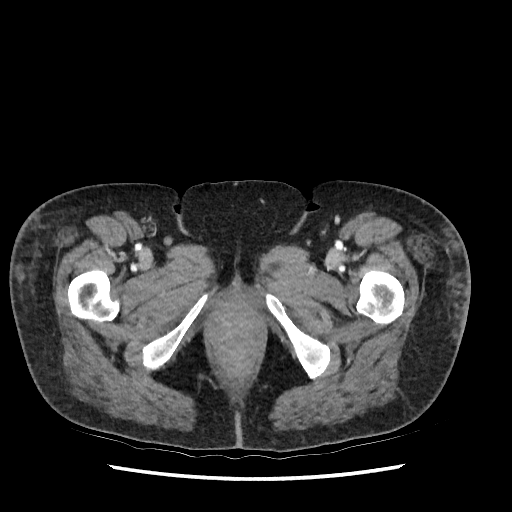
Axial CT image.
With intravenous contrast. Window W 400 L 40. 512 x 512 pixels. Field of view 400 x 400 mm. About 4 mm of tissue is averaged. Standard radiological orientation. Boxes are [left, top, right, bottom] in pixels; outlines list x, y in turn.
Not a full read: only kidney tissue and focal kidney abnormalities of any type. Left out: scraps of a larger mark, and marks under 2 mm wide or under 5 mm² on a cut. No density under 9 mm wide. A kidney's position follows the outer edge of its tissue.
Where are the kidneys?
No kidney is on this slice, which lies about 18 cm below the level of the kidneys.
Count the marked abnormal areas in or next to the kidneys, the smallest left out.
None.